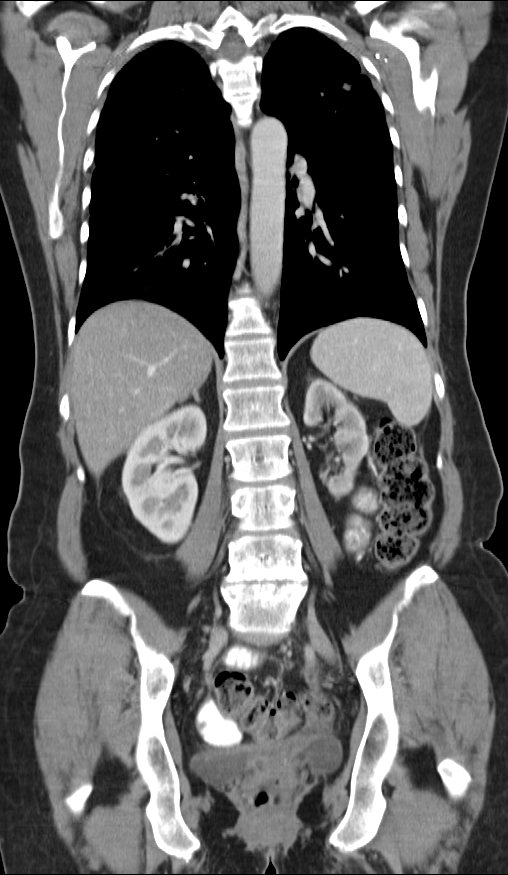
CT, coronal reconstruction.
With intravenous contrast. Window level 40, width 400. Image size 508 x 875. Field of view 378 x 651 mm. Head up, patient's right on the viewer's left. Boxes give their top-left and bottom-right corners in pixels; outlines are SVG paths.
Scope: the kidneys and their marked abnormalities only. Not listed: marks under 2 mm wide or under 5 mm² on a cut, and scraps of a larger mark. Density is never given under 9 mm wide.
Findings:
Right kidney tissue: x1=120 y1=403 x2=209 y2=545. The left renal parenchyma is at x1=301 y1=375 x2=372 y2=500.
No focal abnormality is marked in either kidney on this image.